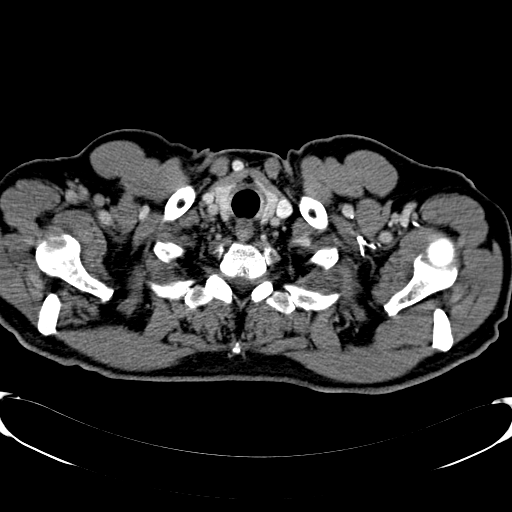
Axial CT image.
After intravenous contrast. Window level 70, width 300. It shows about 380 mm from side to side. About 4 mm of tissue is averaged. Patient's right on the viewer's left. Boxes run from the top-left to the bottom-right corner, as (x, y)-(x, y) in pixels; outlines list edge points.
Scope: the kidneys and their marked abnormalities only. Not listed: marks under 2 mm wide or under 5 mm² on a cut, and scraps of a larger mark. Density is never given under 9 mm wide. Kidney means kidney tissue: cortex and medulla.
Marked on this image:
The slice lies above the level of the kidneys, by about 28 cm; no kidney tissue is cut.